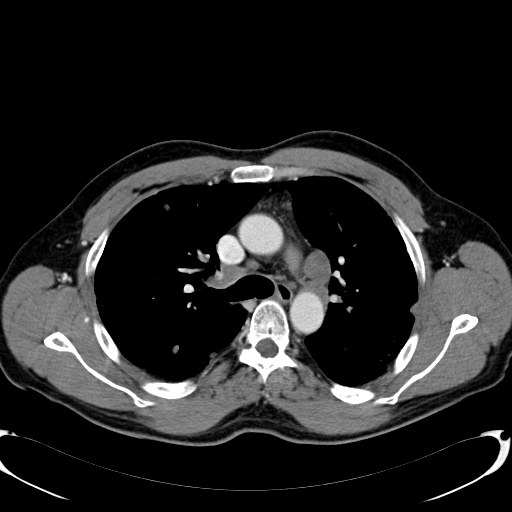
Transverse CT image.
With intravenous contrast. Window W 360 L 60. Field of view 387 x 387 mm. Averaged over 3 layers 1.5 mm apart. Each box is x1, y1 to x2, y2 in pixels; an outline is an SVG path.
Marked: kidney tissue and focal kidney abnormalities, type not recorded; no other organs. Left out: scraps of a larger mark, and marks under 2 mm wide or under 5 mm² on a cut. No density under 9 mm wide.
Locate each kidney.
No kidney is on this slice, which lies roughly 16 cm above the level of the kidney.
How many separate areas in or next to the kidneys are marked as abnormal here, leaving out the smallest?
None.